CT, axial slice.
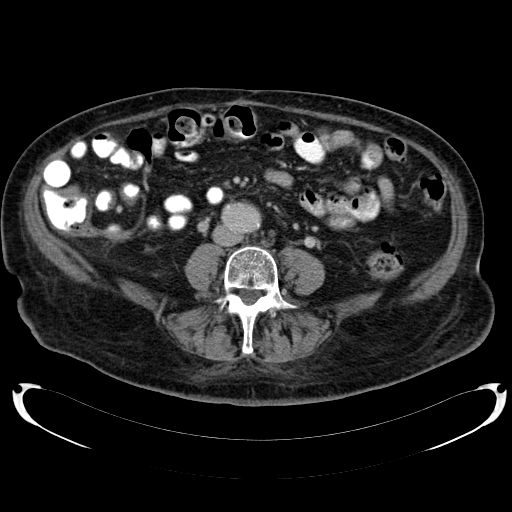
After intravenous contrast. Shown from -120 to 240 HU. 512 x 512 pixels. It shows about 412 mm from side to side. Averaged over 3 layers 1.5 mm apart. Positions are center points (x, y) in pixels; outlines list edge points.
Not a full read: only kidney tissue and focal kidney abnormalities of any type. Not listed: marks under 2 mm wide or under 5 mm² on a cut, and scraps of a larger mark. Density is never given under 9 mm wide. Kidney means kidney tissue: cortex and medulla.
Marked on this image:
This slice is less than 3 cm below the level of the kidneys and shows no kidney.